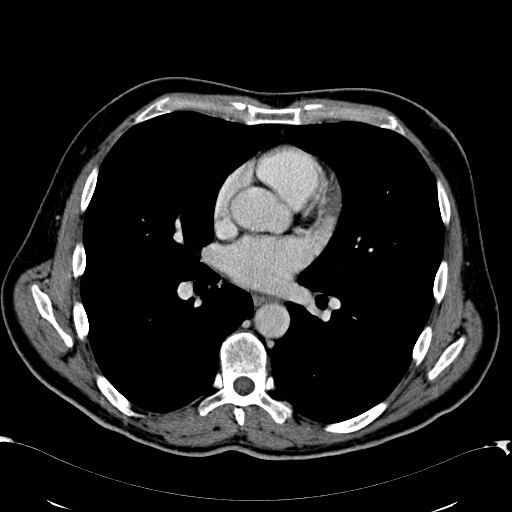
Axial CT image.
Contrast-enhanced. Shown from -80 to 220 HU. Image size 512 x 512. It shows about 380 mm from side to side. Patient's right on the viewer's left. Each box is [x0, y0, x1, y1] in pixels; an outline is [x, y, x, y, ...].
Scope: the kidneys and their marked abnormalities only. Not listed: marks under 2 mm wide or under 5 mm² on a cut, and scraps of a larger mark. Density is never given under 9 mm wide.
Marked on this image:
This slice is roughly 10 cm above the level of the kidneys and shows no kidney.